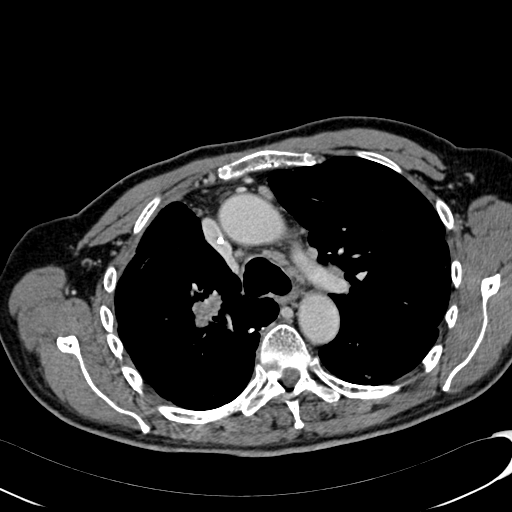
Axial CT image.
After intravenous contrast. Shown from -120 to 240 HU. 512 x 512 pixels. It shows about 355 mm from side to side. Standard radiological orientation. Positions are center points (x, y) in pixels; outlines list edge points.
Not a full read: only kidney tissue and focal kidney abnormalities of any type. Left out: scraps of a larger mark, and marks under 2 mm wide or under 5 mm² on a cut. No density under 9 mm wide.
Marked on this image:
No kidney is on this slice, which lies about 17 cm above the level of the kidneys.